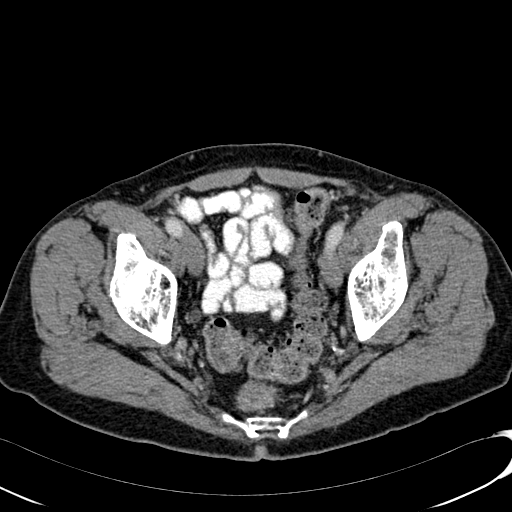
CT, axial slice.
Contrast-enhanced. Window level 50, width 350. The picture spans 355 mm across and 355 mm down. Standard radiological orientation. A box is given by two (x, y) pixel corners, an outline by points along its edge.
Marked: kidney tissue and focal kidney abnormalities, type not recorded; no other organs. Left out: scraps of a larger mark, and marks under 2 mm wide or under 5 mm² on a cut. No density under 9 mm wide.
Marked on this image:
This slice is about 13 cm below the level of the kidneys and shows no kidney.